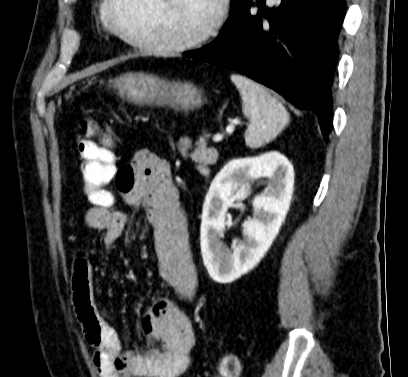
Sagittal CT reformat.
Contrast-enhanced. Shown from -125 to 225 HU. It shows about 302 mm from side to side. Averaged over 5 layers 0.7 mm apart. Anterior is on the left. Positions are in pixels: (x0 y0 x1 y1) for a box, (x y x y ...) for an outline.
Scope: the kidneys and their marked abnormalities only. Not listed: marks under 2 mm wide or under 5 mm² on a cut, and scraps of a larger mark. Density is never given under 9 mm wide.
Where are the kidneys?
Left kidney tissue: (198 149 296 286).
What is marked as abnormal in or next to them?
- The left kidney has an abnormality of 5 by 4 mm, lower pole, at (218 266 227 273).